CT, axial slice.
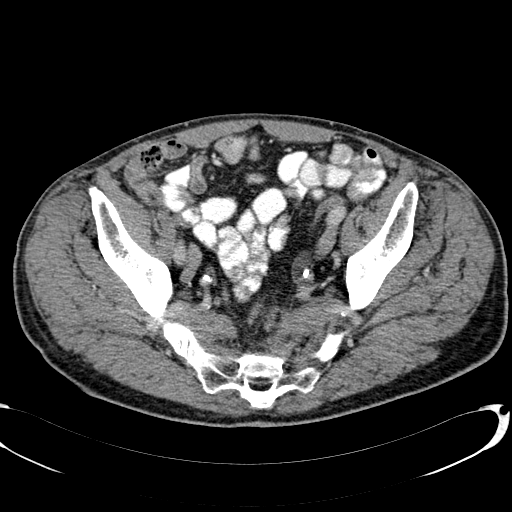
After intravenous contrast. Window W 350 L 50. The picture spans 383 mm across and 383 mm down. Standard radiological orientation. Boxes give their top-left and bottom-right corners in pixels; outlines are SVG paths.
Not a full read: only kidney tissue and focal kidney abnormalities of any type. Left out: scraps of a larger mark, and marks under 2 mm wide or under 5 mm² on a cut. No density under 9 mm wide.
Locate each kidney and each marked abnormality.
No kidney is on this slice, which lies roughly 5 cm below the level of the kidneys.